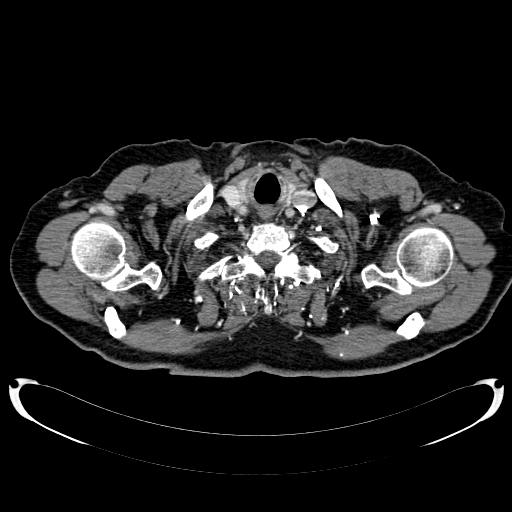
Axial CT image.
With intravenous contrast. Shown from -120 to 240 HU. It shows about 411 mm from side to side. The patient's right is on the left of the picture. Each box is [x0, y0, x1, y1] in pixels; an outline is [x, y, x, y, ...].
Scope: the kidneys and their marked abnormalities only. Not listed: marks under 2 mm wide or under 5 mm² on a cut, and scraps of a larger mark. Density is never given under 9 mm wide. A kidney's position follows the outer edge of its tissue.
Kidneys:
No kidney is on this slice, which lies about 27 cm above the level of the kidneys.